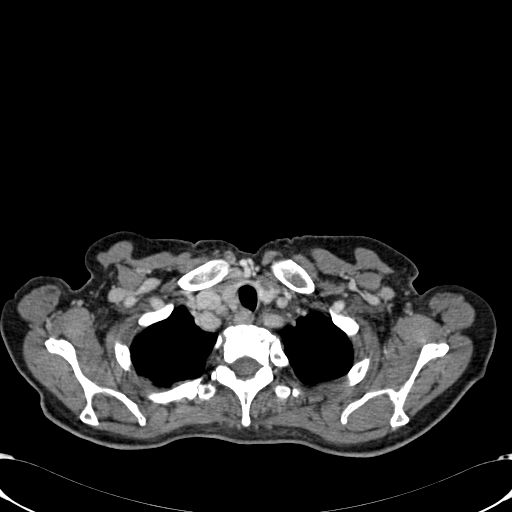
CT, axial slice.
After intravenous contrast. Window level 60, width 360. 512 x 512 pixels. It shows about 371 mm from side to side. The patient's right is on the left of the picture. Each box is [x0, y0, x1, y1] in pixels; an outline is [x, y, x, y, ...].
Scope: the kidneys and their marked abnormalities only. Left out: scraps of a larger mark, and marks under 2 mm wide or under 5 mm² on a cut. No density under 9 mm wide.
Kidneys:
No kidney is on this slice, which lies roughly 27 cm above the level of the kidneys.